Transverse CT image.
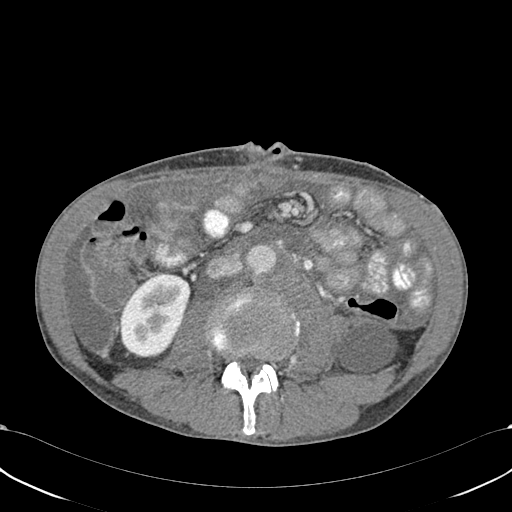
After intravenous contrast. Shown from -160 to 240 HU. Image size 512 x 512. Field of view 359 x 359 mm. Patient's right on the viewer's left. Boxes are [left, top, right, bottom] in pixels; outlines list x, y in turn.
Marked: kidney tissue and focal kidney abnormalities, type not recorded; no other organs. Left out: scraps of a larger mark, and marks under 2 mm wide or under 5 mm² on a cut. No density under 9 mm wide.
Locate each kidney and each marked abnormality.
Right kidney [119, 273, 192, 359], at the level of its lower pole. The left kidney is not seen on this cut.
No focal abnormality is marked in the right kidney on this image.